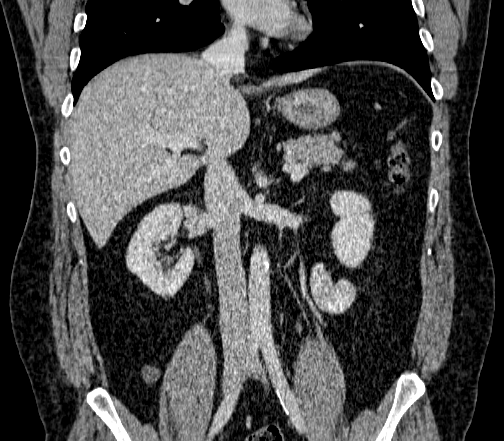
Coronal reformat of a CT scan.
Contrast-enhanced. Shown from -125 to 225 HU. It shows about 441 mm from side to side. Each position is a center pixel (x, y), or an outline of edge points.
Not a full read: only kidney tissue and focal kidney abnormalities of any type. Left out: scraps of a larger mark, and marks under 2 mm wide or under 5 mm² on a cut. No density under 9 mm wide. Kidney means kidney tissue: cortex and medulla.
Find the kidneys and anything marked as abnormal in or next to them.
Right kidney tissue: outline (161, 204) (179, 204) (182, 207) (184, 213) (187, 210) (189, 206) (200, 206) (199, 216) (196, 216) (194, 218) (187, 218) (184, 215) (180, 221) (178, 228) (176, 228) (168, 238) (158, 243) (157, 249) (160, 257) (160, 265) (162, 270) (165, 272) (171, 269) (177, 263) (178, 255) (181, 250) (190, 248) (192, 249) (194, 255) (194, 262) (191, 273) (187, 277) (181, 288) (172, 297) (161, 297) (154, 293) (138, 276) (129, 269) (127, 265) (129, 243) (138, 229) (138, 226) (147, 214) (149, 214). Left kidney tissue: outline (340, 192) (349, 192) (351, 194) (358, 195) (360, 197) (364, 197) (367, 199) (367, 203) (374, 220) (373, 231) (369, 238) (366, 252) (357, 267) (349, 267) (335, 253) (333, 230) (338, 222) (337, 221) (339, 217) (334, 216) (332, 203) (330, 199).
No focal abnormality is marked in either kidney on this image.